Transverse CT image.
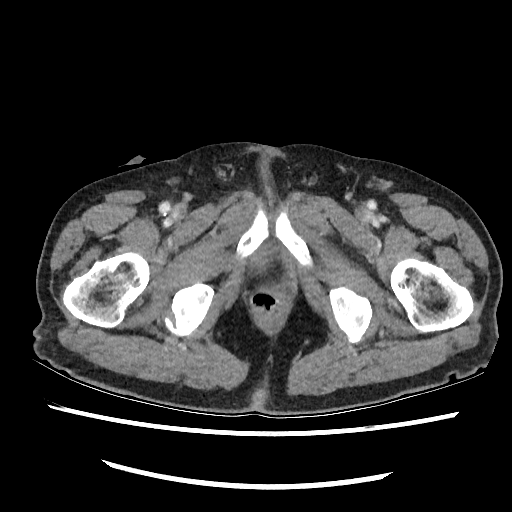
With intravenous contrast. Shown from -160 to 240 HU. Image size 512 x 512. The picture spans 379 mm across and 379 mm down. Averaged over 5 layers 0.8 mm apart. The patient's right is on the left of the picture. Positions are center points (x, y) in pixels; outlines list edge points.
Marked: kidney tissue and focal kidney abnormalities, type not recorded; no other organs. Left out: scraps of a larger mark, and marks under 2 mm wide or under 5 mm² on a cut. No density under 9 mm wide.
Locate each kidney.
No kidney is on this slice, which lies roughly 22 cm below the level of the kidneys.
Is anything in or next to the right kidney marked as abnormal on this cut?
No.
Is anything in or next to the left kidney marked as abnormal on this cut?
No.